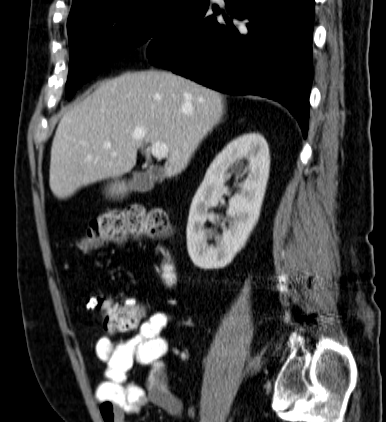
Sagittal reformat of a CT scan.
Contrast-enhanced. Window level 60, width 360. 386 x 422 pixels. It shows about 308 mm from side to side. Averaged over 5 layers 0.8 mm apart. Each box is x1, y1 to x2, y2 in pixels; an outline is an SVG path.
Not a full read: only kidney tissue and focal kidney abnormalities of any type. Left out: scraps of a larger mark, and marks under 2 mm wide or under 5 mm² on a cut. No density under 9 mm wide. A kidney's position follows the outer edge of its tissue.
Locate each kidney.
The right renal parenchyma is at x1=184 y1=130 x2=272 y2=272.
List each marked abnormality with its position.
No focal abnormality is marked in the right kidney on this image.